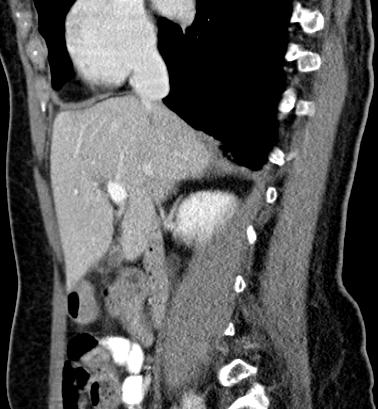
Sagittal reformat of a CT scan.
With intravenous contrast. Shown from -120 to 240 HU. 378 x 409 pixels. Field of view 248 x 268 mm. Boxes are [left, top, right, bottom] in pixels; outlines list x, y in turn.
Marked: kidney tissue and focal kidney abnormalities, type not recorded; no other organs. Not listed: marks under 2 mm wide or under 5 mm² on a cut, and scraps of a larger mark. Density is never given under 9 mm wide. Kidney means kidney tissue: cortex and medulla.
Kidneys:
Right kidney tissue: [172, 189, 239, 245].
No focal abnormality is marked in the right kidney on this image.